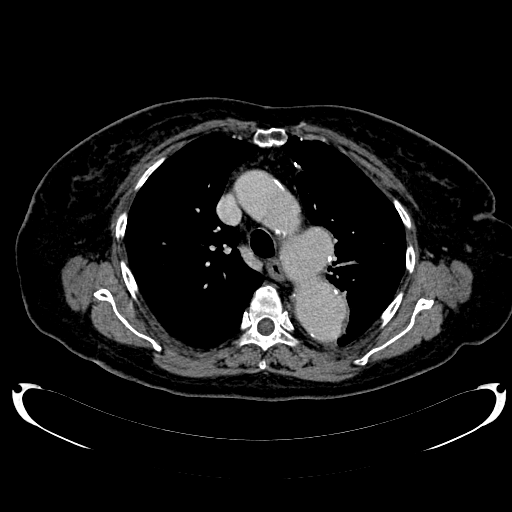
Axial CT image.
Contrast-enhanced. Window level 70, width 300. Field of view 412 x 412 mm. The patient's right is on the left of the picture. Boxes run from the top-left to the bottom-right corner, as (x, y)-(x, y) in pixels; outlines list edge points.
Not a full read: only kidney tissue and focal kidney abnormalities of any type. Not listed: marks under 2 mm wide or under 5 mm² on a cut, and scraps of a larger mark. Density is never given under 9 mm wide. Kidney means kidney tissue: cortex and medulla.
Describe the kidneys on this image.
No kidney is on this slice, which lies about 18 cm above the level of the kidneys.